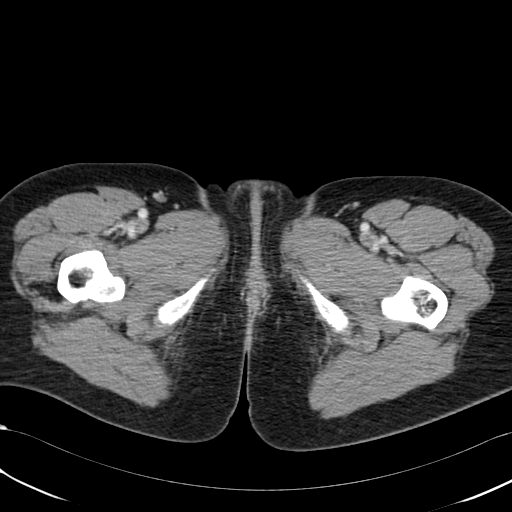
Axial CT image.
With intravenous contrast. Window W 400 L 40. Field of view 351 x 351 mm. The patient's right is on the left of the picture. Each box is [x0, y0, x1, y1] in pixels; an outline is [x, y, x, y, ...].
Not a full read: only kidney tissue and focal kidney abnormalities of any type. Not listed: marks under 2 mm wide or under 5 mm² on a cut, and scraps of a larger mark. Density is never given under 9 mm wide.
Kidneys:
The slice lies below the level of the kidneys, by about 24 cm; no kidney tissue is cut.